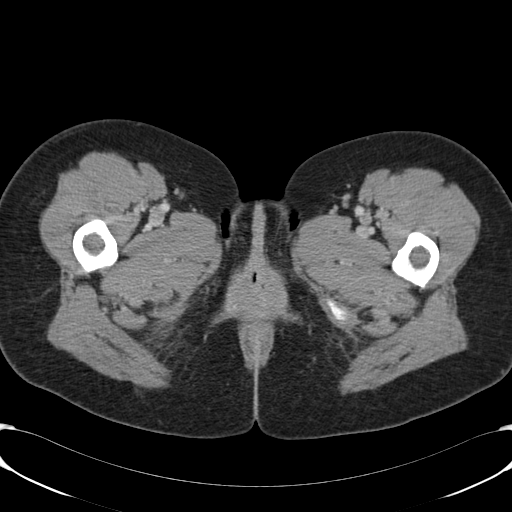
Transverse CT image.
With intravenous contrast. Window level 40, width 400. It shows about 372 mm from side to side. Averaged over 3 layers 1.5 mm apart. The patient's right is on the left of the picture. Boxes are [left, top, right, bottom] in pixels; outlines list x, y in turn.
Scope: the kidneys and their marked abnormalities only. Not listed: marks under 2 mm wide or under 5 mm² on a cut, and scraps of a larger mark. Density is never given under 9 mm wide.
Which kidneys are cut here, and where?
No kidney is on this slice, which lies about 22 cm below the level of the kidneys.
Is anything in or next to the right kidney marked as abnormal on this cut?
No.
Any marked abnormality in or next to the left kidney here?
No.